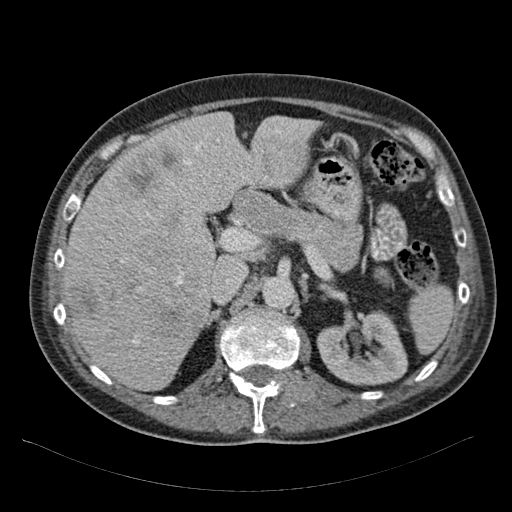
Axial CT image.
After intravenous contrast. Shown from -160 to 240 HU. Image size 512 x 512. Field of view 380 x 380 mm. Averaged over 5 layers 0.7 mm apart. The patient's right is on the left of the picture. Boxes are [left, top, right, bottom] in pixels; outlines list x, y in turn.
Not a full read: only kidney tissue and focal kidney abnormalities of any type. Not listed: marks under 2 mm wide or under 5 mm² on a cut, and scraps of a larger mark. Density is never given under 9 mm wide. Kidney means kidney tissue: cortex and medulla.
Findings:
The right kidney is not seen on this cut. Left kidney [315, 310, 410, 387], cut through its interpolar region.
No lesion is recorded in the left kidney on this cut.